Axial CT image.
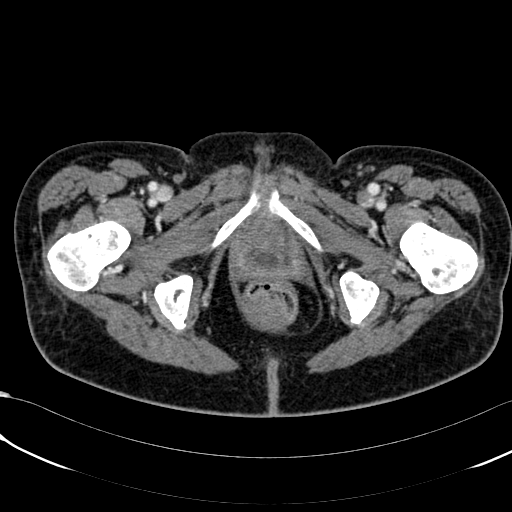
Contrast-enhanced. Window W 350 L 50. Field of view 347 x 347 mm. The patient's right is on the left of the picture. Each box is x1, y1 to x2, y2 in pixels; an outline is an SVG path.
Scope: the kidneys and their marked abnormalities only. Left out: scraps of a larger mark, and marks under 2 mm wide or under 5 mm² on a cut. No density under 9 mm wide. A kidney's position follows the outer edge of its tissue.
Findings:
The slice lies below the level of the kidneys, by about 18 cm; no kidney tissue is cut.